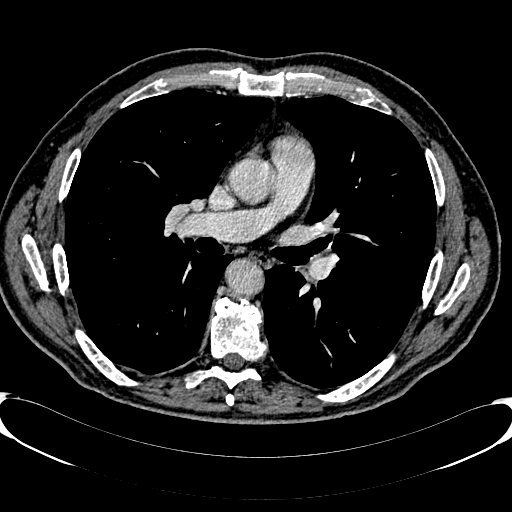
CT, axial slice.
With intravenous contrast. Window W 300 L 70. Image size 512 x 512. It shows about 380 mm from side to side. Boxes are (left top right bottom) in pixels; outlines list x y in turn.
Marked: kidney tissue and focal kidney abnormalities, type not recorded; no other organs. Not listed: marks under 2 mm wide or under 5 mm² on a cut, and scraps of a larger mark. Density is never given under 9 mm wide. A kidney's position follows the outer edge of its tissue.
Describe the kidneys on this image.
The slice lies above the level of the kidneys, by roughly 15 cm; no kidney tissue is cut.